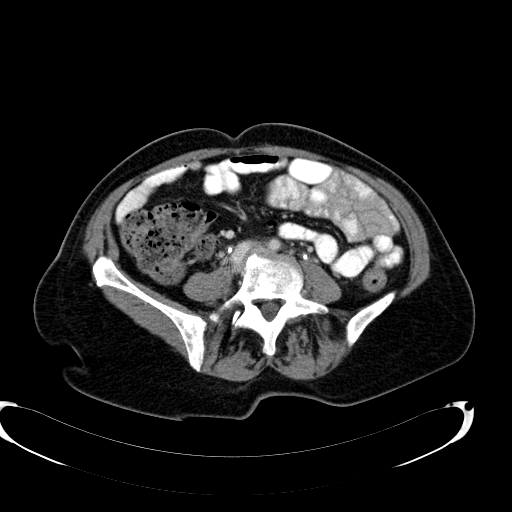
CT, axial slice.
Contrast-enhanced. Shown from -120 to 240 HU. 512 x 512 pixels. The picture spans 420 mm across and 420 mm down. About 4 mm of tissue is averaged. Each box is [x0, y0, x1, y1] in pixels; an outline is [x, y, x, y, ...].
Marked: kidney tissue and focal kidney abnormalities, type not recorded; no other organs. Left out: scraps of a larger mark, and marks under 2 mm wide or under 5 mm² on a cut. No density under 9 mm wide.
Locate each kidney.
No kidney is on this slice, which lies roughly 5 cm below the level of the kidneys.
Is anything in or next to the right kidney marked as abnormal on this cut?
No.
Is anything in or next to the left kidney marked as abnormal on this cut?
No.